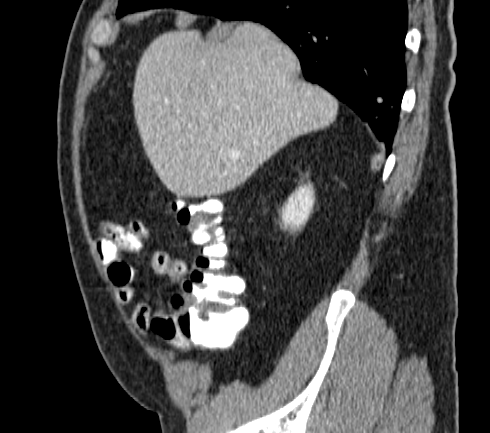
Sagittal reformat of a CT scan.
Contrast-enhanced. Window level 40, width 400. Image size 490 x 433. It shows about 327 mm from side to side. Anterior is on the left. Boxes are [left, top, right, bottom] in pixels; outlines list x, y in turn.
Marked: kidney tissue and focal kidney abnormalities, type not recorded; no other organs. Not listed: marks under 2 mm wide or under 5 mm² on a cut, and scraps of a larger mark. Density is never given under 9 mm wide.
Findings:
Right kidney tissue: [280, 182, 316, 229].
The right kidney shows no marked focal lesion here.